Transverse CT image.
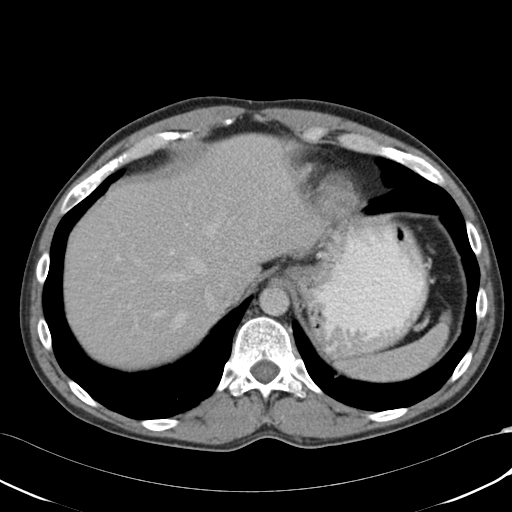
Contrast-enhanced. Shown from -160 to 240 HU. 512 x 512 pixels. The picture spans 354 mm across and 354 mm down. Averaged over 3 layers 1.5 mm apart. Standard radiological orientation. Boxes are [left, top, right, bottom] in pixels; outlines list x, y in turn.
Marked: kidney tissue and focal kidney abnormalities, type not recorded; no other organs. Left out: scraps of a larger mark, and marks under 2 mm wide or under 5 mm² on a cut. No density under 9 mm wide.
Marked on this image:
The slice lies above the level of the kidneys, by about 4 cm; no kidney tissue is cut.